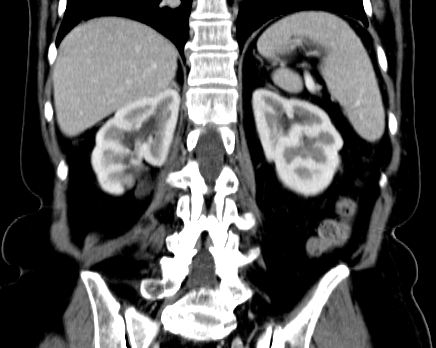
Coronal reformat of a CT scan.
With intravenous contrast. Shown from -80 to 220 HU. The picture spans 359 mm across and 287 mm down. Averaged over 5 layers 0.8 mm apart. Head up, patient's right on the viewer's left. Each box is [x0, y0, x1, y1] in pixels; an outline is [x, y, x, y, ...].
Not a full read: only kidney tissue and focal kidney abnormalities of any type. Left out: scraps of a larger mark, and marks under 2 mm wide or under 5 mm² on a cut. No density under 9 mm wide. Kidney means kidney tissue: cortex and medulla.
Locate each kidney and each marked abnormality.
Right kidney [89, 87, 182, 197]. Left kidney tissue: [251, 85, 345, 197].
No lesion is recorded in either kidney on this cut.